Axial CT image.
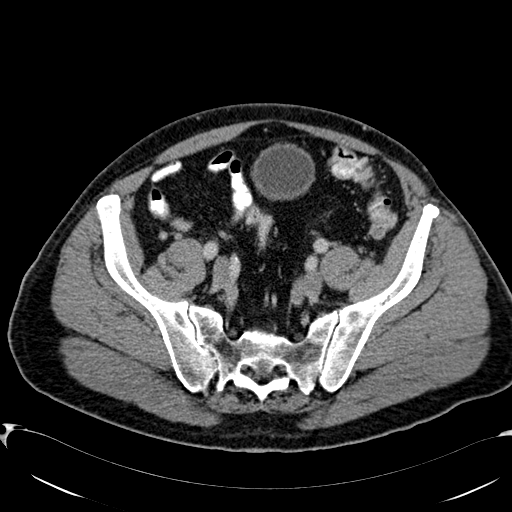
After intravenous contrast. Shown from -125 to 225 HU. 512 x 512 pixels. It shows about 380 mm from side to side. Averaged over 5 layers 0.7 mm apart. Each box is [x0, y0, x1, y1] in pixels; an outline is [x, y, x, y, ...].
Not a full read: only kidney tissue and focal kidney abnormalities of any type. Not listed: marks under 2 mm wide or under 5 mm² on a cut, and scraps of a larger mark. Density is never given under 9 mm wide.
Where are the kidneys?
No kidney is on this slice, which lies about 10 cm below the level of the kidney.
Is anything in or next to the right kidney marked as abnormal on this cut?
No.
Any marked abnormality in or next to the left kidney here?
No.